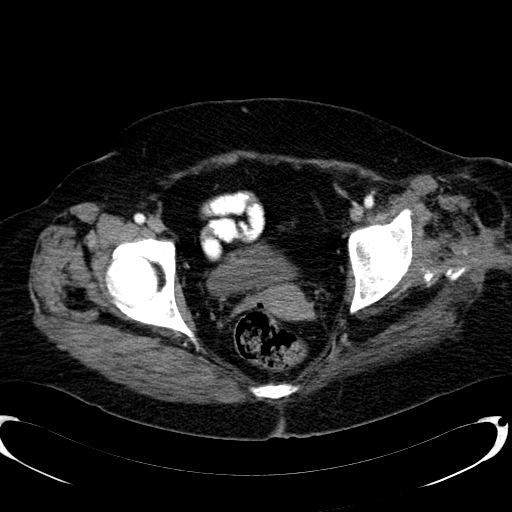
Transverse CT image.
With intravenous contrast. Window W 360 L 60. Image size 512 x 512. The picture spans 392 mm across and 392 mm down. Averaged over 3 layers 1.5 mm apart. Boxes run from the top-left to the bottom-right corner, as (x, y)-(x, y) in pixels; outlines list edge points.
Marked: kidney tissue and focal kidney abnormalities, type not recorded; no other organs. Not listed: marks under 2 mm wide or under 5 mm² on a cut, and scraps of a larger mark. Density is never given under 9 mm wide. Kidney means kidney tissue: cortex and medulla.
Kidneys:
No kidney is on this slice, which lies about 18 cm below the level of the kidneys.